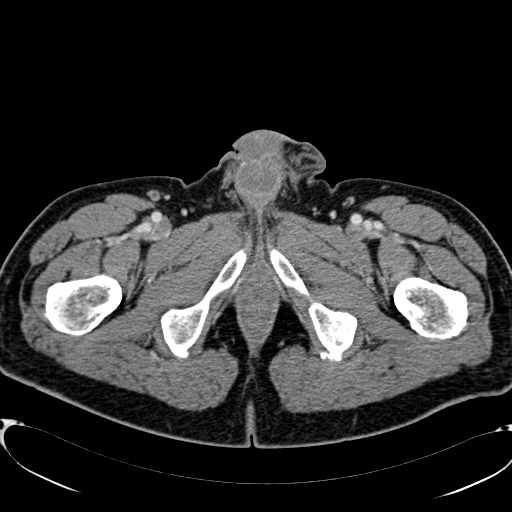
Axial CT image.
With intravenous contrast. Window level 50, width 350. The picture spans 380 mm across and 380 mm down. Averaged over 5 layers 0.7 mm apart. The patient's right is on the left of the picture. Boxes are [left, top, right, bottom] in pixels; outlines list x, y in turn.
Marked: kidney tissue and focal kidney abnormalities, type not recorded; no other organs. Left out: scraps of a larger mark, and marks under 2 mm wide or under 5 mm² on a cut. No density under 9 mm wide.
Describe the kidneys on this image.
No kidney is on this slice, which lies roughly 23 cm below the level of the kidney.